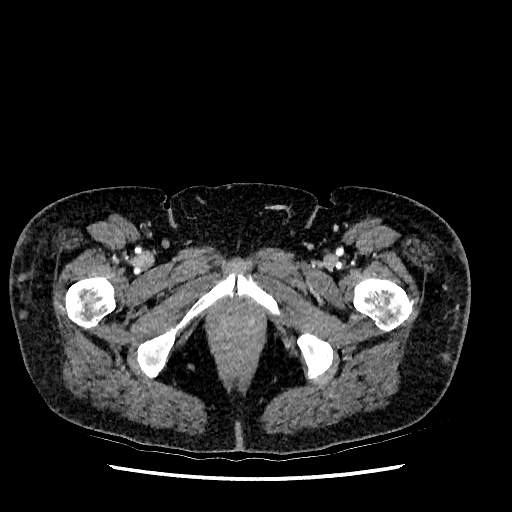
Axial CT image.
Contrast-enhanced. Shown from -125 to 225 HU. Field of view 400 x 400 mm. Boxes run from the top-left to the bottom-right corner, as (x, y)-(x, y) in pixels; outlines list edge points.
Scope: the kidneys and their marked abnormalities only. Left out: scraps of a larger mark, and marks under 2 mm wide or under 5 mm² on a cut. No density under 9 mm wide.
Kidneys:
The slice lies below the level of the kidneys, by roughly 18 cm; no kidney tissue is cut.